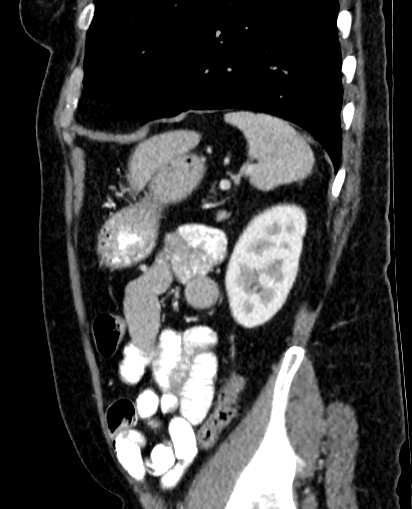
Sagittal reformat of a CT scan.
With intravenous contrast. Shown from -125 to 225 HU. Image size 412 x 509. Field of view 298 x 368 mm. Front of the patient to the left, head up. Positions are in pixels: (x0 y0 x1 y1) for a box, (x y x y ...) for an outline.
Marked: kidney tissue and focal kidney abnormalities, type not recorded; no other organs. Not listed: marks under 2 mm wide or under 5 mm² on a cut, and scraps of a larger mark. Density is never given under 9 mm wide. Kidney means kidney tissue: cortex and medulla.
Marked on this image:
Left kidney (224 204 308 329).
No focal abnormality is marked in the left kidney on this image.